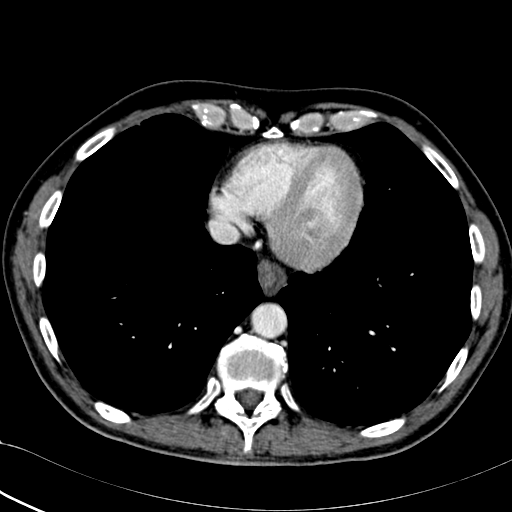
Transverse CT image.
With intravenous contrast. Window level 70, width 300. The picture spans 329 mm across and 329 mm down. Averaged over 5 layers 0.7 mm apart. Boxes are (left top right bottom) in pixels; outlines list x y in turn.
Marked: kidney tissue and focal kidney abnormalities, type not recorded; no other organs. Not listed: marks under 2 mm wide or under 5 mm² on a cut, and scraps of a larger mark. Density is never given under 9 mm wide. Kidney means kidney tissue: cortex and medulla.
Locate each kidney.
This slice is roughly 6 cm above the level of the kidney and shows no kidney.
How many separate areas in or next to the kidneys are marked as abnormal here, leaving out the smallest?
None.